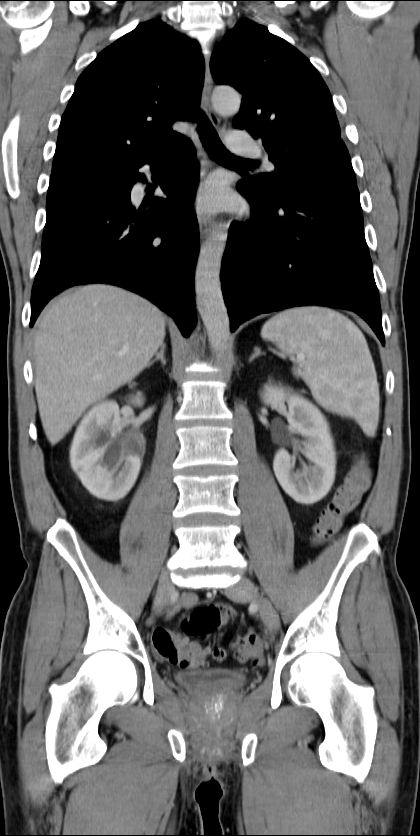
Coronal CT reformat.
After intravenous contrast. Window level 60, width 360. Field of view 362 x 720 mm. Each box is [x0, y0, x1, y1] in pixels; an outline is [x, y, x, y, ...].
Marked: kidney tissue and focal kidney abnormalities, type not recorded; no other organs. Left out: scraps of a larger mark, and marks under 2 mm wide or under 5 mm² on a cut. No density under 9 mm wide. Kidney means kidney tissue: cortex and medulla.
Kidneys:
Right kidney tissue: in two parts, outline [104, 400, 113, 400, 120, 407, 120, 416, 122, 419, 121, 436, 124, 439, 132, 438, 128, 441, 138, 442, 139, 441, 135, 434, 143, 434, 145, 438, 145, 448, 137, 480, 129, 493, 122, 500, 116, 502, 99, 500, 89, 493, 72, 469, 72, 440, 75, 431, 87, 411, 97, 403] and [128, 391, 145, 408]. Left kidney tissue: [259, 381, 339, 507].
Abnormality of the right kidney, at [127, 431, 140, 443]; only its edge is cut here.
The left kidney shows no marked abnormality here.